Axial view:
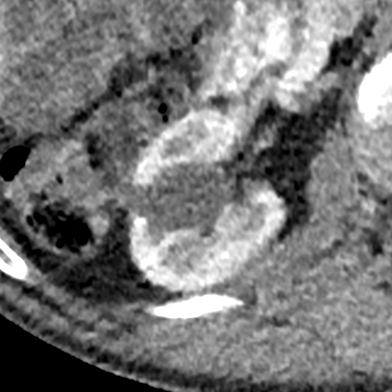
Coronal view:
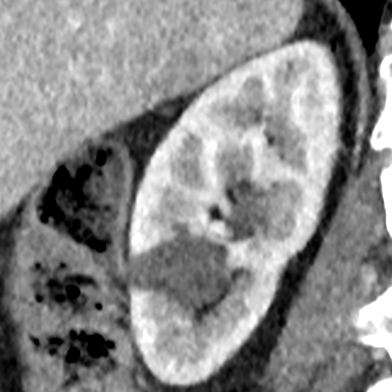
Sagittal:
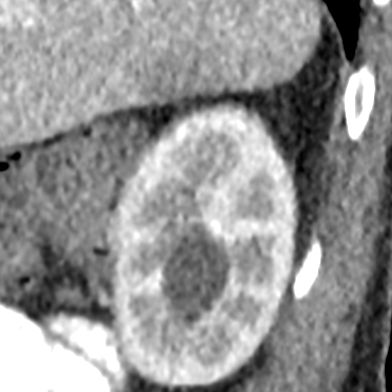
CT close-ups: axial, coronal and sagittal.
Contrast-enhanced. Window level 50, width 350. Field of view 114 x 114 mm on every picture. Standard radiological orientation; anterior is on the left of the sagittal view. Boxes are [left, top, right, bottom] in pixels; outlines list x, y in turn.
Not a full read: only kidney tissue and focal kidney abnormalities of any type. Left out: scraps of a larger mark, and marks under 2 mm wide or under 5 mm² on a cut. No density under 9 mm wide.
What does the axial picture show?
Right kidney tissue: in two parts, outline [249, 184, 259, 184, 264, 188, 269, 188, 280, 199, 283, 216, 281, 224, 272, 239, 233, 276, 201, 290, 175, 291, 154, 283, 141, 266, 134, 261, 131, 254, 132, 212, 137, 211, 140, 216, 148, 221, 149, 233, 155, 239, 159, 239, 166, 232, 179, 232, 182, 230, 196, 232, 197, 236, 194, 239, 184, 240, 182, 243, 183, 250, 188, 251, 192, 247, 203, 245, 205, 240, 211, 242, 216, 240, 216, 226, 226, 206, 232, 203, 241, 205, 242, 201, 238, 196, 243, 193] and outline [196, 110, 225, 111, 222, 114, 241, 131, 238, 144, 221, 160, 212, 163, 192, 161, 187, 164, 177, 164, 164, 170, 155, 178, 153, 183, 145, 185, 140, 190, 137, 199, 132, 198, 132, 184, 146, 152, 171, 125, 176, 125, 188, 115, 193, 115].
32 x 26 mm abnormality of the right kidney, at [136, 156, 244, 253]; about 25 HU inside, lower than the kidney tissue beside it (about 145 HU).
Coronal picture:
Right kidney tissue: outline [304, 38, 316, 40, 327, 50, 336, 72, 339, 91, 336, 153, 330, 166, 318, 222, 308, 242, 278, 274, 265, 313, 251, 337, 243, 346, 210, 379, 203, 383, 190, 387, 169, 384, 156, 375, 139, 350, 134, 332, 131, 292, 136, 288, 158, 294, 167, 301, 174, 303, 195, 323, 199, 323, 208, 317, 214, 316, 219, 310, 218, 301, 223, 294, 220, 287, 226, 282, 229, 272, 240, 268, 233, 266, 230, 259, 238, 254, 254, 223, 255, 187, 251, 178, 246, 175, 236, 173, 229, 175, 221, 198, 214, 202, 209, 209, 201, 225, 200, 232, 193, 233, 185, 223, 178, 225, 167, 239, 141, 257, 139, 268, 133, 271, 131, 268, 131, 239, 134, 201, 138, 190, 143, 183, 155, 151, 203, 92, 232, 69, 251, 60, 256, 55, 273, 47, 283, 46, 295, 39].
32 x 29 mm abnormality of the right kidney, lateral part, outline [181, 223, 186, 223, 196, 234, 207, 234, 227, 242, 230, 262, 234, 266, 240, 267, 230, 272, 226, 283, 220, 288, 222, 293, 217, 298, 218, 313, 207, 317, 199, 323, 193, 322, 173, 303, 166, 301, 161, 296, 132, 286, 132, 274, 138, 269, 141, 256, 166, 239, 171, 234, 172, 229].
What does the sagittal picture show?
The right renal parenchyma is at [111, 104, 302, 391].
The right kidney has an abnormality of 31 x 29 mm, outline [185, 220, 200, 222, 215, 239, 232, 252, 248, 245, 254, 247, 258, 254, 258, 263, 249, 271, 241, 271, 236, 266, 233, 267, 227, 288, 224, 294, 216, 299, 213, 309, 194, 320, 184, 320, 180, 304, 169, 300, 162, 293, 163, 269, 152, 258, 153, 249, 167, 229, 179, 225].
Axial [136, 156, 244, 253], coronal [130, 221, 242, 325] and sagittal [150, 218, 260, 322] show the same abnormality: right kidney, at the junction of the lower pole and interpolar region, transverse 31 mm, AP 31 mm, craniocaudal 29 mm.